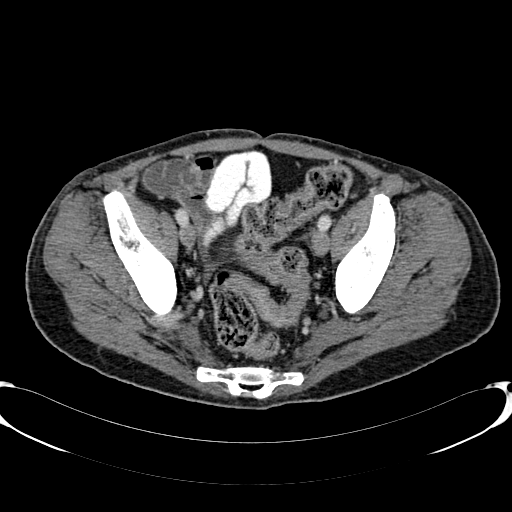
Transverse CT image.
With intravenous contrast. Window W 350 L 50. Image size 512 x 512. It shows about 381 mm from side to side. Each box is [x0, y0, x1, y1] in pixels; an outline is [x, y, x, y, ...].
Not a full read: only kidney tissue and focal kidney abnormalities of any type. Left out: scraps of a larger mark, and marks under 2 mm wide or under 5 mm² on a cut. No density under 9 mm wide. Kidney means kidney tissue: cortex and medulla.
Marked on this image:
This slice is roughly 14 cm below the level of the kidneys and shows no kidney.